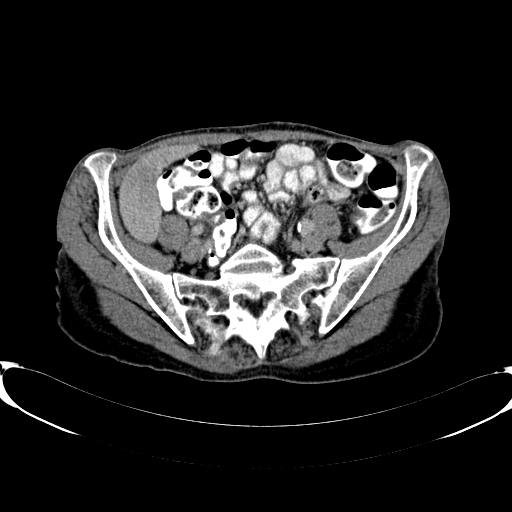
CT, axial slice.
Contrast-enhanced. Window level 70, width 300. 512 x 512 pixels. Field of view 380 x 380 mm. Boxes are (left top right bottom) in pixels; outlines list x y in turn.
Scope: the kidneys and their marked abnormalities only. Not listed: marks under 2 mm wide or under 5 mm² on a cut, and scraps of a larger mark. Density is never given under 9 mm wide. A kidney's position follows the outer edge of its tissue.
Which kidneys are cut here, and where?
The slice lies below the level of the kidneys, by roughly 6 cm; no kidney tissue is cut.
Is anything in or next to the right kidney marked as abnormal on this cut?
No.
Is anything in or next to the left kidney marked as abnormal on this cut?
No.